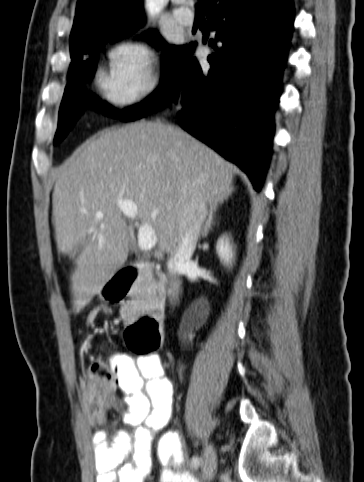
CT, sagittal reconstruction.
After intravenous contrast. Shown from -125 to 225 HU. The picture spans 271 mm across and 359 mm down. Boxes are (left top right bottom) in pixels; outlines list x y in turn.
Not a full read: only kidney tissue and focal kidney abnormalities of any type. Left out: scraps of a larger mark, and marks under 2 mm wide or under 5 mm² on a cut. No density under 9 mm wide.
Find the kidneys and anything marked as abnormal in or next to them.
Right kidney (216 235 236 265).
No focal abnormality is marked in the right kidney on this image.